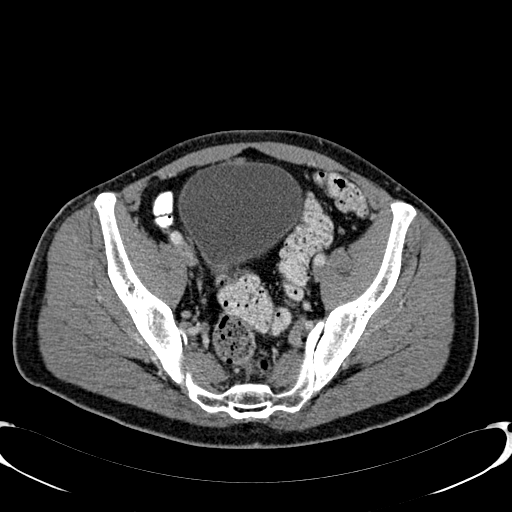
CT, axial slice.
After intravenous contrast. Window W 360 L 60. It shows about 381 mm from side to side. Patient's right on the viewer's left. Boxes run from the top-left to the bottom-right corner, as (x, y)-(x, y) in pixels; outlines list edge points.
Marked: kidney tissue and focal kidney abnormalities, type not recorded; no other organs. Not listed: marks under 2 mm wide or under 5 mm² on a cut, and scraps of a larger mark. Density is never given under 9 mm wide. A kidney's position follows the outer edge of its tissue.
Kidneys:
The slice lies below the level of the kidneys, by roughly 14 cm; no kidney tissue is cut.